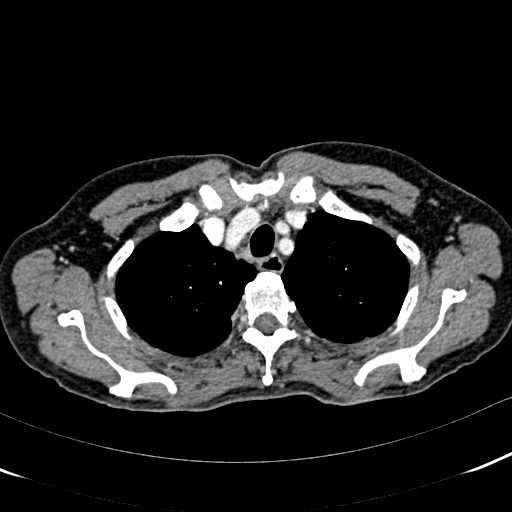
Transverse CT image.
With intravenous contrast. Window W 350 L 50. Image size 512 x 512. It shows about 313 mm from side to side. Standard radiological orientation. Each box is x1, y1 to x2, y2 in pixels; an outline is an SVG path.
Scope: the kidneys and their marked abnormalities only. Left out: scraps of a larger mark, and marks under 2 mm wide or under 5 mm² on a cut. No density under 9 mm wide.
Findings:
The slice lies above the level of the kidneys, by roughly 19 cm; no kidney tissue is cut.